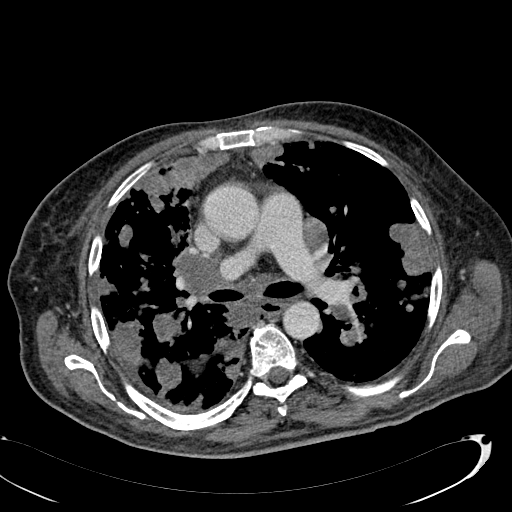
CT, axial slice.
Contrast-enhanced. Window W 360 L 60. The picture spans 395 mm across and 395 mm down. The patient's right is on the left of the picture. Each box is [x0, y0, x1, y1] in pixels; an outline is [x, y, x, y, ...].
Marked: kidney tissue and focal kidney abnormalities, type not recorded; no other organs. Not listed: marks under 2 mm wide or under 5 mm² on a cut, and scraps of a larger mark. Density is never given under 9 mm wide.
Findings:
This slice is roughly 15 cm above the level of the kidneys and shows no kidney.